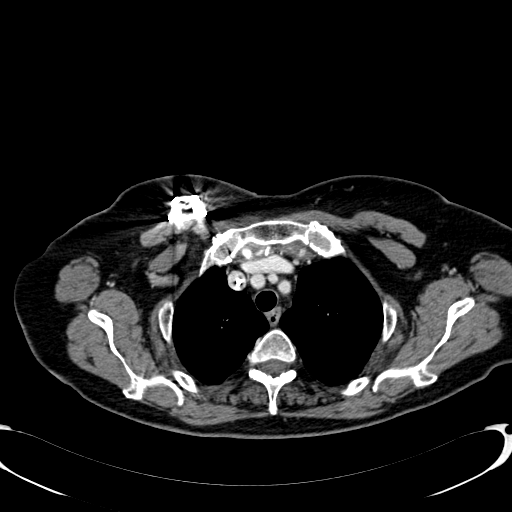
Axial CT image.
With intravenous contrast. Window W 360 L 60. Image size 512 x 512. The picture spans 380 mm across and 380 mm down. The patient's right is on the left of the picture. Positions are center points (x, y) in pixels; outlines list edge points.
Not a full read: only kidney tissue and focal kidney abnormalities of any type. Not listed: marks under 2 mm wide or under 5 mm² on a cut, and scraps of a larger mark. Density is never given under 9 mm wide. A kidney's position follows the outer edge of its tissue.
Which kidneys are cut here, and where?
The slice lies above the level of the kidneys, by about 21 cm; no kidney tissue is cut.
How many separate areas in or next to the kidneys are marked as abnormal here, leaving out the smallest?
None.